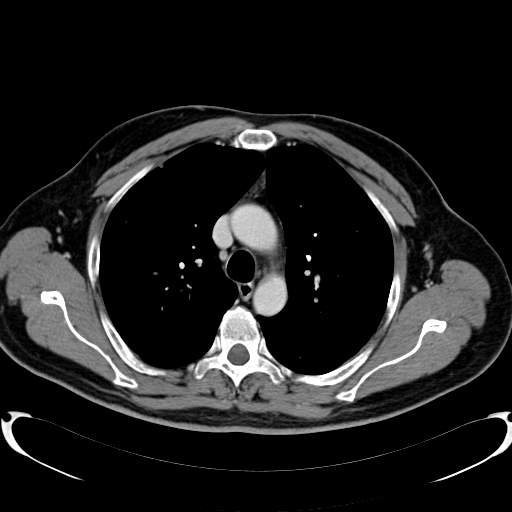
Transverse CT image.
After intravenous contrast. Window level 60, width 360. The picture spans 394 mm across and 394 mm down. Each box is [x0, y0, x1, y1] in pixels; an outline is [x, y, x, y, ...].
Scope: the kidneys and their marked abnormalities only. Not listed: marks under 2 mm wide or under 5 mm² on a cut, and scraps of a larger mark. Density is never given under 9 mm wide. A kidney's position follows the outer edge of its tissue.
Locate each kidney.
This slice is roughly 18 cm above the level of the kidneys and shows no kidney.
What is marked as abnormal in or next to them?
None.